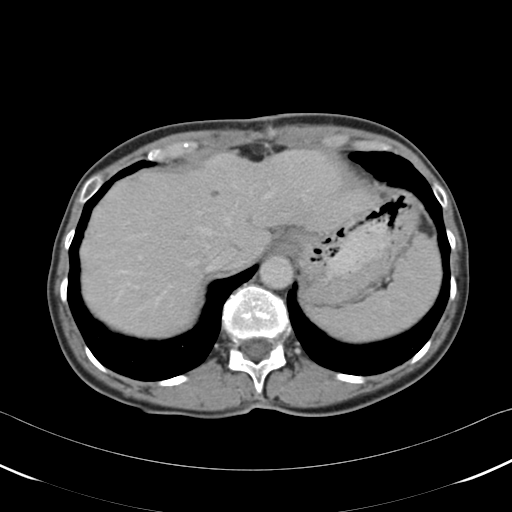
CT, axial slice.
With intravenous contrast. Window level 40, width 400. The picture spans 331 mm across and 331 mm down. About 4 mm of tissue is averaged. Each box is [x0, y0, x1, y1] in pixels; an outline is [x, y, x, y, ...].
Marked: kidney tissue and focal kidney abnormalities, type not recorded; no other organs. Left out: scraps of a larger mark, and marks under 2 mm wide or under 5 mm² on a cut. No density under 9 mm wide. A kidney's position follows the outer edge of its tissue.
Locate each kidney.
No kidney is on this slice, which lies roughly 3 cm above the level of the kidneys.
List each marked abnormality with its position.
None.